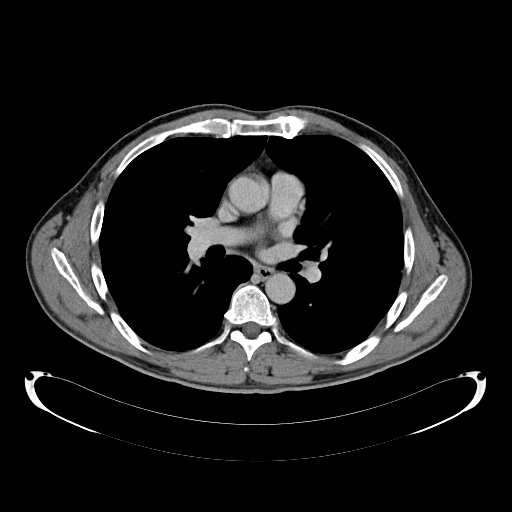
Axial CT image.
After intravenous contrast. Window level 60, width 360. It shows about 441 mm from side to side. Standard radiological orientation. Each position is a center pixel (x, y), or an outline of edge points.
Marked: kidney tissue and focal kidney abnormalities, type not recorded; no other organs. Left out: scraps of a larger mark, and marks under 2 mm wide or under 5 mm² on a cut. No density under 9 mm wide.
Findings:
No kidney is on this slice, which lies roughly 15 cm above the level of the kidneys.